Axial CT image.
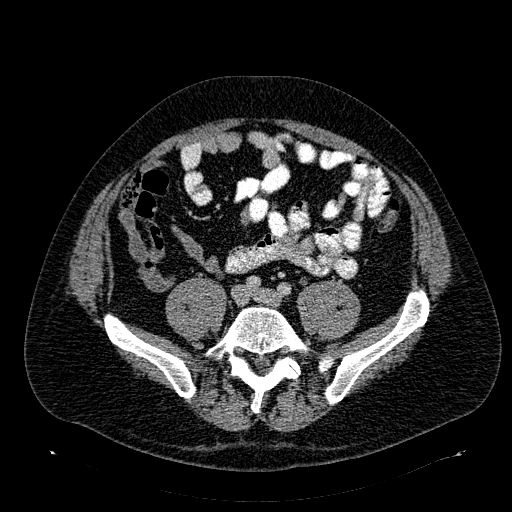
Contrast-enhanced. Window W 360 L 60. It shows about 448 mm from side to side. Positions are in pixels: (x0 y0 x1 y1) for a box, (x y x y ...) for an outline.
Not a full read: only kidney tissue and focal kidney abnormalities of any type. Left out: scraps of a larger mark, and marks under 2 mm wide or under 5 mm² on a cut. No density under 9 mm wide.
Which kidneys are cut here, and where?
The slice lies below the level of the kidneys, by about 7 cm; no kidney tissue is cut.
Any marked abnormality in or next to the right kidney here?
No.
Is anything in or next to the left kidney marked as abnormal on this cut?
No.